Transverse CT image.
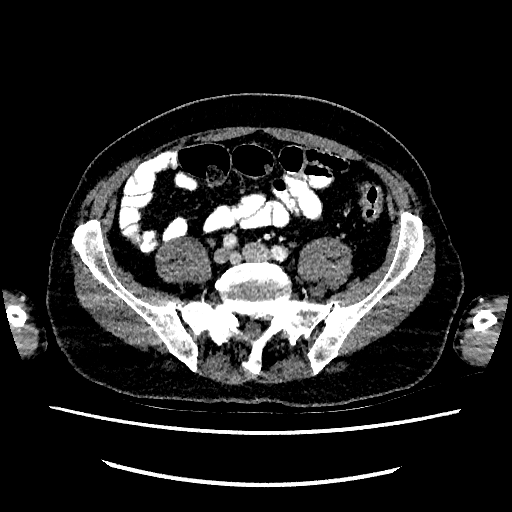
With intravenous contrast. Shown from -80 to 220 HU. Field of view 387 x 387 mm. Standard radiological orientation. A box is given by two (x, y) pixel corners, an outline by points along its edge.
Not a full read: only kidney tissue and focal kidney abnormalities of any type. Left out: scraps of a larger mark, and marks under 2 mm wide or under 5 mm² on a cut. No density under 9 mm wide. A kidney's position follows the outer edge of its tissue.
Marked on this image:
This slice is roughly 8 cm below the level of the kidney and shows no kidney.